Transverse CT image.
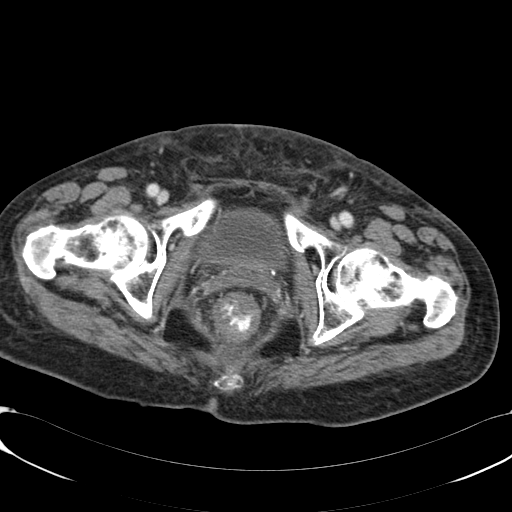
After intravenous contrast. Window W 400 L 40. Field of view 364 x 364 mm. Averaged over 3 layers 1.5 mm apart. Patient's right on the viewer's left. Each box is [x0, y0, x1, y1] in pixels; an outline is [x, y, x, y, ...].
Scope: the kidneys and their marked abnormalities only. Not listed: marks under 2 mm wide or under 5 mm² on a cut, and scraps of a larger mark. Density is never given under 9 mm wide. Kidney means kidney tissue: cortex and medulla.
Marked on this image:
No kidney is on this slice, which lies about 16 cm below the level of the kidneys.